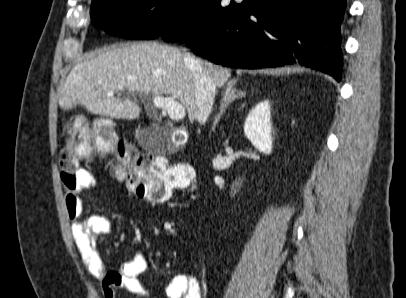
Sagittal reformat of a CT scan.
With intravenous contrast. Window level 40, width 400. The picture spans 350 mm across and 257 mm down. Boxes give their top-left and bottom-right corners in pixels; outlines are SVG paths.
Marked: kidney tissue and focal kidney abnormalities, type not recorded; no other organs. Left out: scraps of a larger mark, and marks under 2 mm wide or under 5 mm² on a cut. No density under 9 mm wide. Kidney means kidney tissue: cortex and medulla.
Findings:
Right kidney tissue: x1=243 y1=100 x2=275 y2=155.
No focal lesion is recorded in the right kidney on this cut.